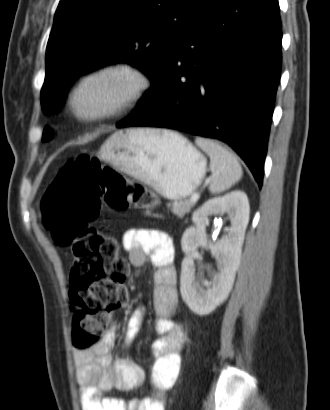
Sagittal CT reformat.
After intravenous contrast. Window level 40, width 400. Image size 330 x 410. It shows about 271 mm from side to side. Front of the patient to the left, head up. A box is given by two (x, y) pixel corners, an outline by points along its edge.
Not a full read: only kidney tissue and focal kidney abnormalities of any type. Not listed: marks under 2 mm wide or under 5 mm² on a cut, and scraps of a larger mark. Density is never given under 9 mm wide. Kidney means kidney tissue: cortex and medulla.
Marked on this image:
The left renal parenchyma is at (178, 189)-(251, 318).
No focal abnormality is marked in the left kidney on this image.